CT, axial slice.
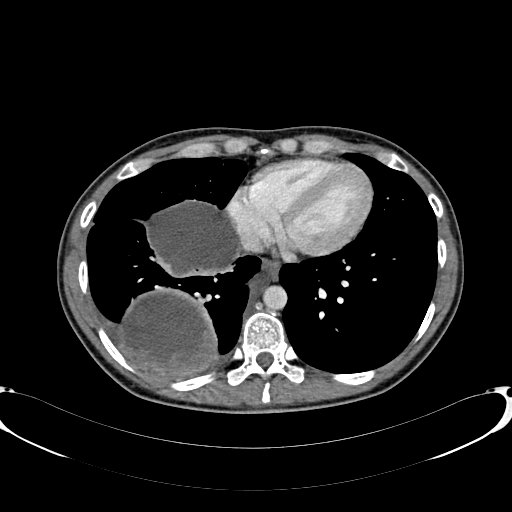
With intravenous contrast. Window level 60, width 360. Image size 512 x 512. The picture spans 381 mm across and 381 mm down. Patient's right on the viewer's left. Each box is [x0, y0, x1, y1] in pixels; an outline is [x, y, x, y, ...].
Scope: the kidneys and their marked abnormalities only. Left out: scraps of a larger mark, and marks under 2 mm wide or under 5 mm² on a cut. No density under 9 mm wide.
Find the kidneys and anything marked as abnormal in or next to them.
The slice lies above the level of the kidneys, by roughly 6 cm; no kidney tissue is cut.